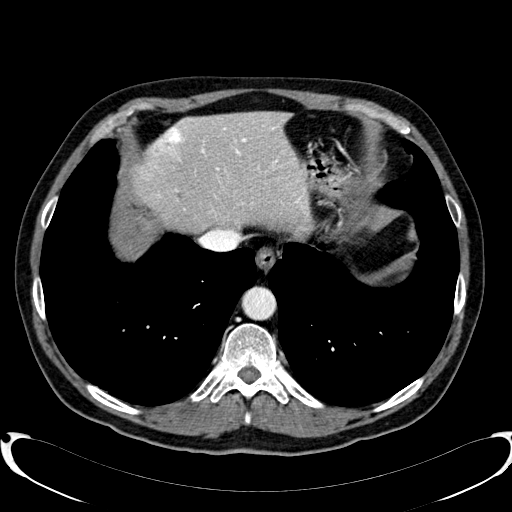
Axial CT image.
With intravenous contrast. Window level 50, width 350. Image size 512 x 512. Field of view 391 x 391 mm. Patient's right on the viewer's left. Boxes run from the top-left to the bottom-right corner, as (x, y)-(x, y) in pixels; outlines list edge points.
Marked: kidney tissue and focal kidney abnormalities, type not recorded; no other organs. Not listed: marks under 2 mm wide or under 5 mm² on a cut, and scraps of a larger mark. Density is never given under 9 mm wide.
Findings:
The slice lies above the level of the kidney, by about 7 cm; no kidney tissue is cut.